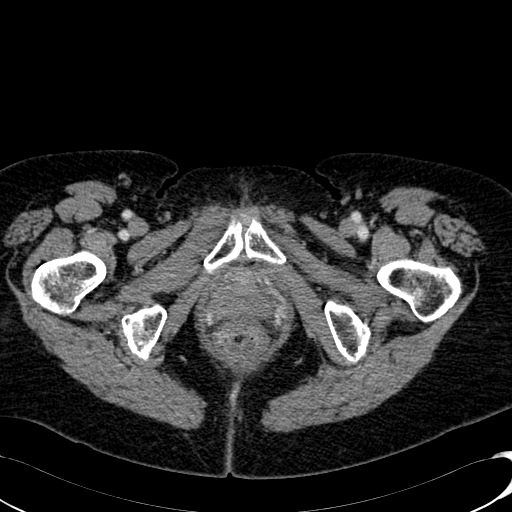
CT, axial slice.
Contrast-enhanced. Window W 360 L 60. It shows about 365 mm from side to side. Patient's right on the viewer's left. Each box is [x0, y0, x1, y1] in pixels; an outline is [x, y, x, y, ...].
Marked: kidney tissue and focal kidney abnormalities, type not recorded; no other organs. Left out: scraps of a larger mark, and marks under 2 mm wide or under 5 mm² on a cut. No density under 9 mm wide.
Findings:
No kidney is on this slice, which lies about 17 cm below the level of the kidneys.